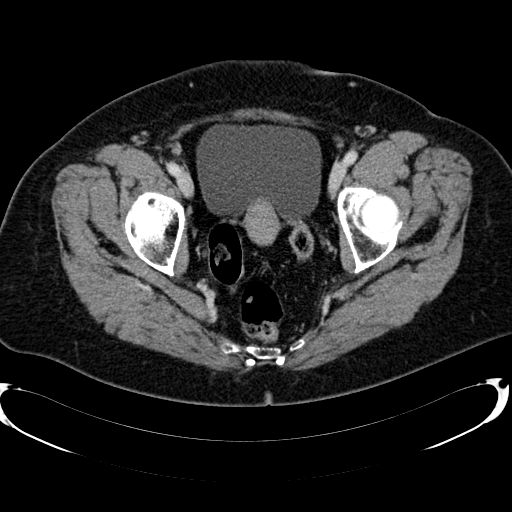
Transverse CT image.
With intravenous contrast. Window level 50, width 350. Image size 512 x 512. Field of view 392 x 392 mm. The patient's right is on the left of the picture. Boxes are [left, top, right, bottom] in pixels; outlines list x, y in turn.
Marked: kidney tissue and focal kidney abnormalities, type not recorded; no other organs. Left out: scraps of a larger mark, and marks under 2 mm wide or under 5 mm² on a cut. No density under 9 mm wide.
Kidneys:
This slice is about 14 cm below the level of the kidneys and shows no kidney.